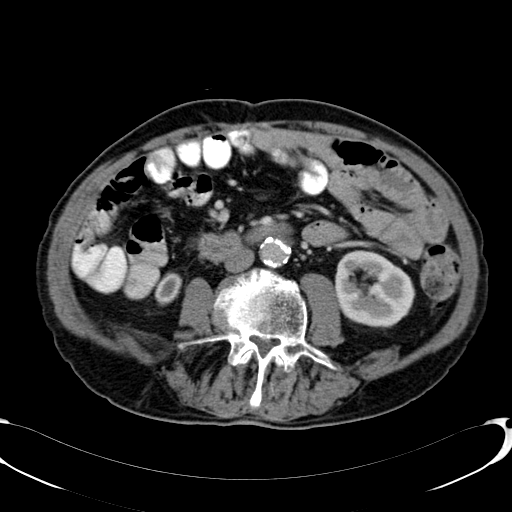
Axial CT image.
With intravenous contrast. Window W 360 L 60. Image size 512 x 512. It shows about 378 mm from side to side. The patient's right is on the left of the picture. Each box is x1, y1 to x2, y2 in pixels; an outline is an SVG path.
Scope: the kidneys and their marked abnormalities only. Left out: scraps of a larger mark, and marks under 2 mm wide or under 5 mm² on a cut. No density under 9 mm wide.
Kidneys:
Right kidney x1=154 y1=272 x2=184 y2=305, cut through its lower pole. Left kidney tissue: x1=334 y1=249 x2=416 y2=328.
No abnormality is recorded in either kidney on this cut.